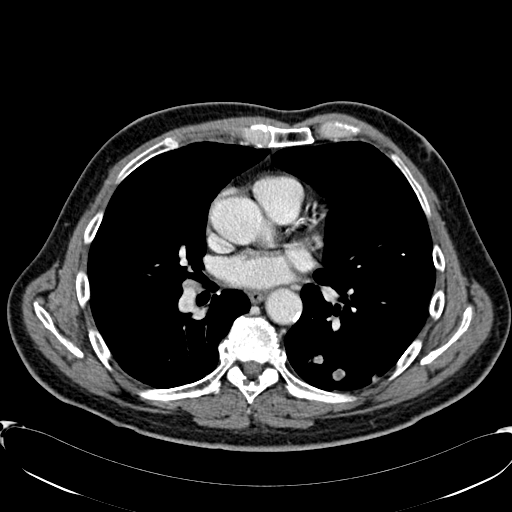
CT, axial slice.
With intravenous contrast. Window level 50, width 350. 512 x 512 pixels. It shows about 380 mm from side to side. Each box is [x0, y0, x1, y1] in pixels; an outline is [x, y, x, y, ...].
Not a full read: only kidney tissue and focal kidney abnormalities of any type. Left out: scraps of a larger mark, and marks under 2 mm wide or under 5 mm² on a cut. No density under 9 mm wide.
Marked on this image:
The slice lies above the level of the kidney, by about 12 cm; no kidney tissue is cut.